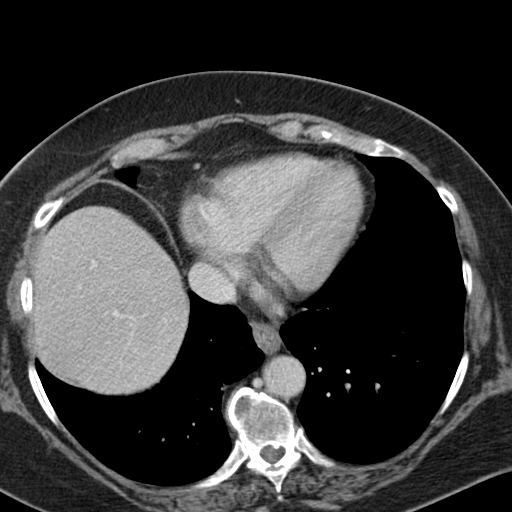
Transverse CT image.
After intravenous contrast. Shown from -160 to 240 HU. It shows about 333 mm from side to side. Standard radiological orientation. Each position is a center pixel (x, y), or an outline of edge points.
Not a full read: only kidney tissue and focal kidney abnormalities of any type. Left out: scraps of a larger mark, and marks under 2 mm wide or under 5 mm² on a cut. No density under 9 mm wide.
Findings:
This slice is roughly 7 cm above the level of the kidneys and shows no kidney.